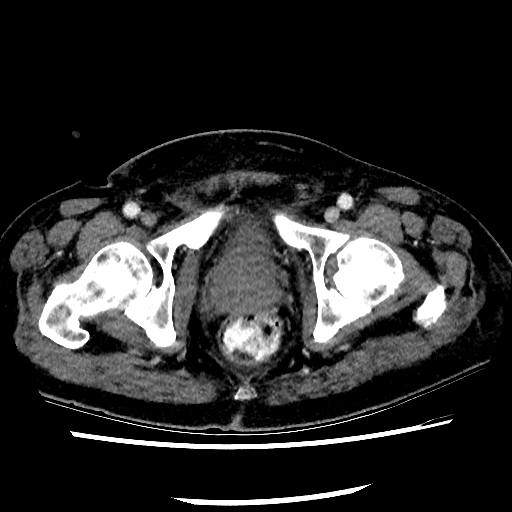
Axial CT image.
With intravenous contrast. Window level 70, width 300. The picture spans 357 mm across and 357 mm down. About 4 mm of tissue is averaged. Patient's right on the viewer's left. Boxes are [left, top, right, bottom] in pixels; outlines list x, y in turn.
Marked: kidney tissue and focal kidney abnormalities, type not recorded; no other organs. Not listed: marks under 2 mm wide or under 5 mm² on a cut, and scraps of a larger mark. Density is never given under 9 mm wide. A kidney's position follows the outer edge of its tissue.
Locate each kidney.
This slice is roughly 12 cm below the level of the kidneys and shows no kidney.
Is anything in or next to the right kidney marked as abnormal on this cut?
No.
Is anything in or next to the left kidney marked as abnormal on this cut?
No.